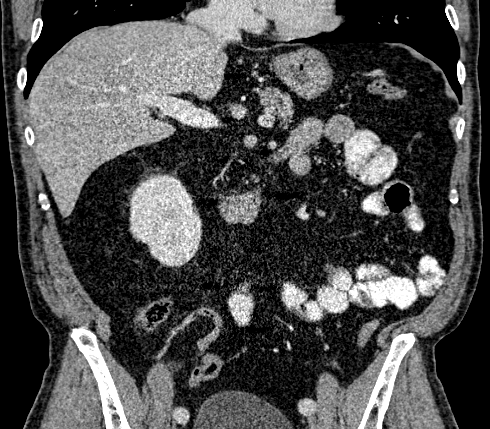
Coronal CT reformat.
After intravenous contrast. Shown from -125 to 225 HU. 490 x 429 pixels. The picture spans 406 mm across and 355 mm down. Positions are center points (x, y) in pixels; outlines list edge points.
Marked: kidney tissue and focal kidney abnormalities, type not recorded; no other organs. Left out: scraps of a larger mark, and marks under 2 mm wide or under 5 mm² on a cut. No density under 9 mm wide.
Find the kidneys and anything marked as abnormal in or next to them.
Right kidney tissue: outline (152, 178) (169, 178) (183, 185) (186, 195) (191, 199) (190, 204) (193, 213) (198, 216) (198, 220) (200, 223) (200, 240) (198, 250) (183, 265) (164, 265) (149, 252) (146, 247) (133, 235) (131, 231) (130, 225) (132, 219) (130, 217) (130, 211) (133, 194) (146, 180). The left kidney is not seen on this cut.
No abnormality is recorded in the right kidney on this cut.